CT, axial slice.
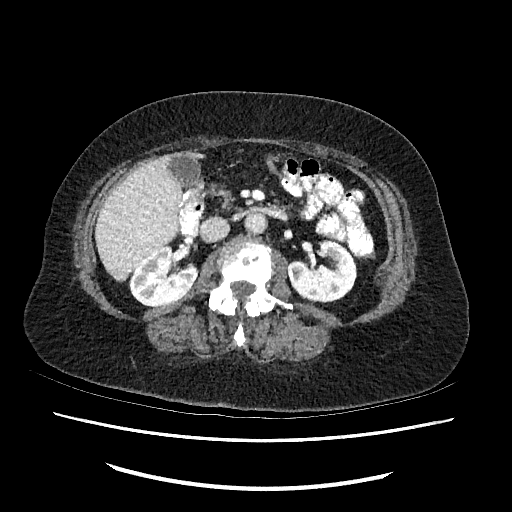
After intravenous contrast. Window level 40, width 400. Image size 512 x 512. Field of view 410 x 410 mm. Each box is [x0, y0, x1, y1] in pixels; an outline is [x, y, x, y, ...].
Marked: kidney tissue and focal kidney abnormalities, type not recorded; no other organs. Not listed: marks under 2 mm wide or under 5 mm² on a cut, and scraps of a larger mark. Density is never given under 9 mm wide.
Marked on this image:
Right kidney tissue: [128, 245, 200, 309]. The left renal parenchyma is at [286, 239, 358, 304], at the level of its interpolar region.
No focal lesion is recorded in either kidney on this cut.